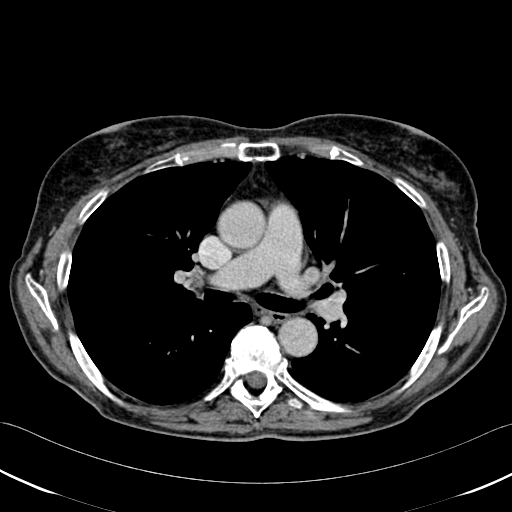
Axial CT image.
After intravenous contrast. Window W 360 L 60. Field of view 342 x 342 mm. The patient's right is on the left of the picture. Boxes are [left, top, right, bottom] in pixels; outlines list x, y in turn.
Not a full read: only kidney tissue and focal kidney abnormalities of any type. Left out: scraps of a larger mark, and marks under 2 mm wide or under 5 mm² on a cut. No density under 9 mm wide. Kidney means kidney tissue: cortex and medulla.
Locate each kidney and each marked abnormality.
This slice is about 15 cm above the level of the kidneys and shows no kidney.